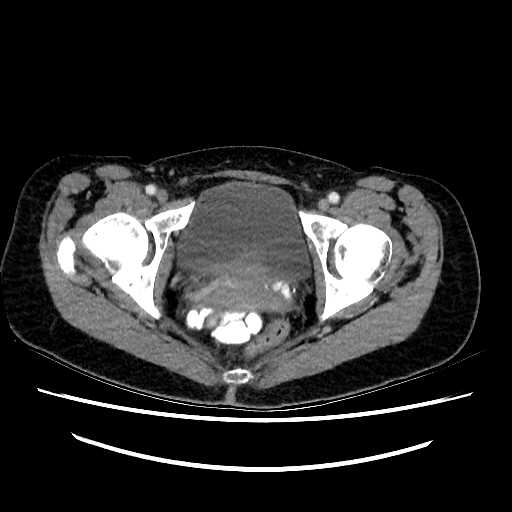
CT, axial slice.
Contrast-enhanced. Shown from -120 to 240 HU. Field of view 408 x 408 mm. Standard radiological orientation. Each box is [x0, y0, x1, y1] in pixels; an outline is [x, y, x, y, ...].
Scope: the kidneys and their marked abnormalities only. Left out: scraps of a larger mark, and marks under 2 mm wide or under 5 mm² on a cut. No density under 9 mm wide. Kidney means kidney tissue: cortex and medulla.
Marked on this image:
The slice lies below the level of the kidneys, by roughly 19 cm; no kidney tissue is cut.